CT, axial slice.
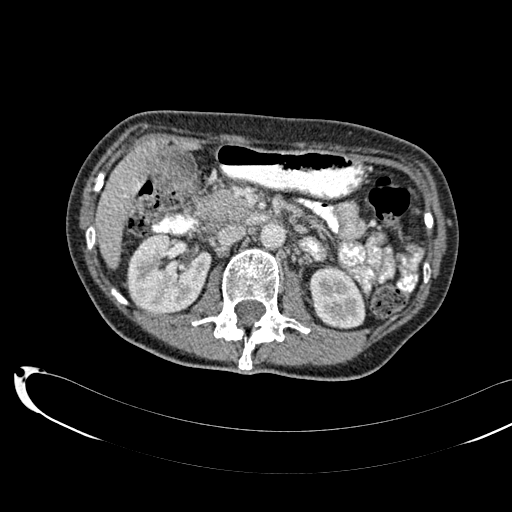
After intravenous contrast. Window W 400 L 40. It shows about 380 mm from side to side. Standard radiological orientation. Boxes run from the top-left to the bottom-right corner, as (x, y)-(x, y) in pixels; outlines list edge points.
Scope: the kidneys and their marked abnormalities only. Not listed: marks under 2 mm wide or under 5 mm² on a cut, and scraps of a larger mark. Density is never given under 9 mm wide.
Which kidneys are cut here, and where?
Right kidney tissue: (125, 232)-(212, 315), at the level of its middle third. Left kidney tissue: (309, 266)-(367, 329), cut through its lower third.
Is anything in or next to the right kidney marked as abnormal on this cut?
None to list on this cut.
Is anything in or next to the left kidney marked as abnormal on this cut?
No. No abnormality is recorded in the left kidney on this cut.